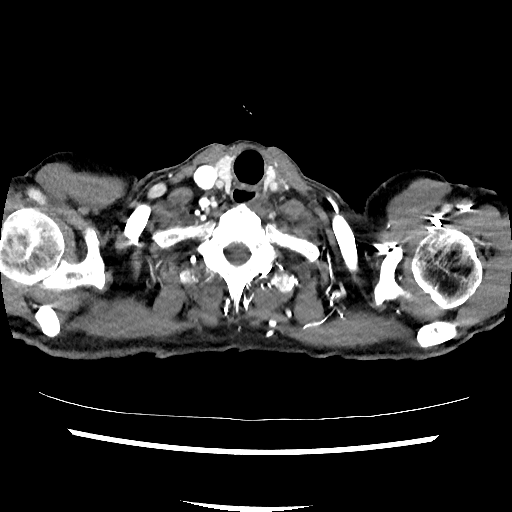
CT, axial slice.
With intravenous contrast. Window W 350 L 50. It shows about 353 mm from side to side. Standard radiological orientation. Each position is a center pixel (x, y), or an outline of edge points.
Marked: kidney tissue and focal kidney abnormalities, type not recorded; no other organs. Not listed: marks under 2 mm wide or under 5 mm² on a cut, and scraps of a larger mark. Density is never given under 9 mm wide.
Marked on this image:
The slice lies above the level of the kidneys, by roughly 24 cm; no kidney tissue is cut.